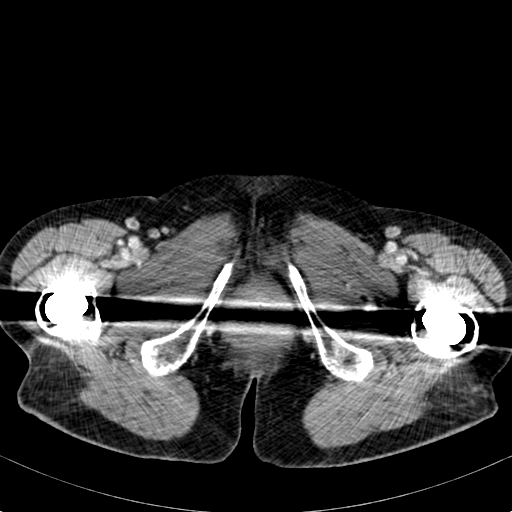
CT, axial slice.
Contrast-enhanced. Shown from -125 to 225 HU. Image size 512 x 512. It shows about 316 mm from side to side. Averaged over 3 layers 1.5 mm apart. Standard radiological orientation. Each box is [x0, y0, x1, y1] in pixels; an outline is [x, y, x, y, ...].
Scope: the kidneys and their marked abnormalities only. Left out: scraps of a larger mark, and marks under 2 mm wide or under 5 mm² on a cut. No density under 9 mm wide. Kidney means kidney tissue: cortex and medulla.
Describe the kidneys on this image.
This slice is roughly 22 cm below the level of the kidneys and shows no kidney.